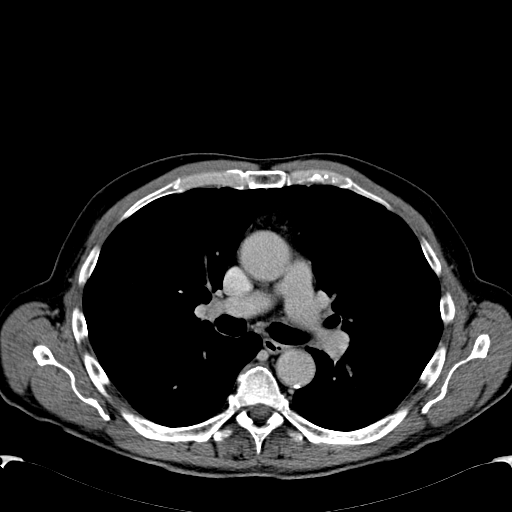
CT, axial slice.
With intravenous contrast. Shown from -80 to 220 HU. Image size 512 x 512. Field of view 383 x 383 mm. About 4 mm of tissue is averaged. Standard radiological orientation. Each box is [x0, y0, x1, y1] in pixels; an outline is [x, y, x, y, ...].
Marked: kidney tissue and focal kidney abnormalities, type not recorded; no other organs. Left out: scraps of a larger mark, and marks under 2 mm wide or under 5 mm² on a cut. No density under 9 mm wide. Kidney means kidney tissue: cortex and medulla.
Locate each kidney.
The slice lies above the level of the kidneys, by about 14 cm; no kidney tissue is cut.
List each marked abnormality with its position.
None.